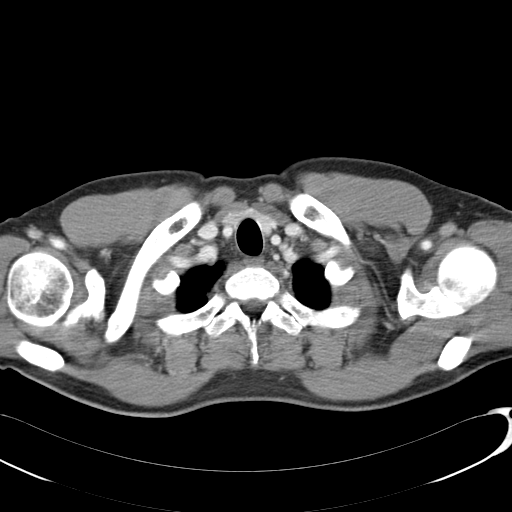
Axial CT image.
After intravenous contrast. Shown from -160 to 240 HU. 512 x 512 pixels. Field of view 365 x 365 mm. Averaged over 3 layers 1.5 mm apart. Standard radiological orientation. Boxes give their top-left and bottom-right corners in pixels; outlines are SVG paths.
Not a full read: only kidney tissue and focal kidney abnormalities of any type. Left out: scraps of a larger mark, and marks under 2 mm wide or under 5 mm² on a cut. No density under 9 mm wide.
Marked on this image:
The slice lies above the level of the kidneys, by about 27 cm; no kidney tissue is cut.